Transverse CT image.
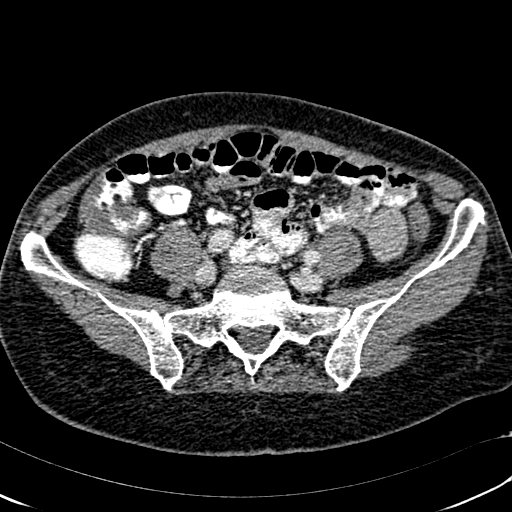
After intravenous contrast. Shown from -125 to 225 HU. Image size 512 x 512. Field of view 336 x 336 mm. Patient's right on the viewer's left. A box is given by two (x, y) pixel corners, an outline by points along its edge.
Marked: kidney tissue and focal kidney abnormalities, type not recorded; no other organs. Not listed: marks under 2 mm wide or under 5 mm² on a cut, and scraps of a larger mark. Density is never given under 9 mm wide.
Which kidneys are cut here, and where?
No kidney is on this slice, which lies about 6 cm below the level of the kidneys.
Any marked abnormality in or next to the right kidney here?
No.
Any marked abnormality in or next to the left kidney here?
No.